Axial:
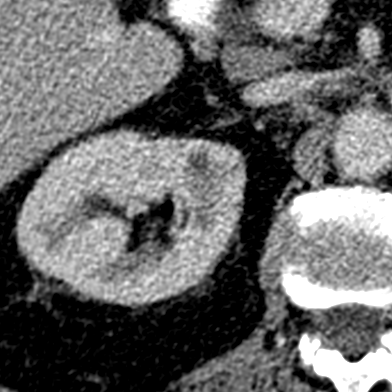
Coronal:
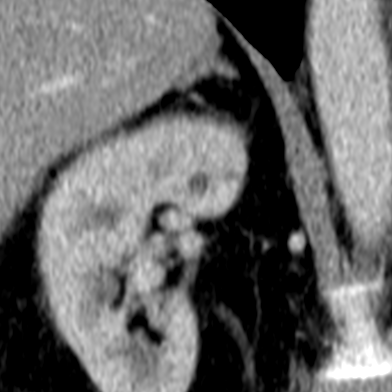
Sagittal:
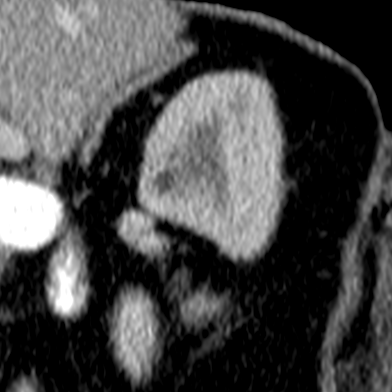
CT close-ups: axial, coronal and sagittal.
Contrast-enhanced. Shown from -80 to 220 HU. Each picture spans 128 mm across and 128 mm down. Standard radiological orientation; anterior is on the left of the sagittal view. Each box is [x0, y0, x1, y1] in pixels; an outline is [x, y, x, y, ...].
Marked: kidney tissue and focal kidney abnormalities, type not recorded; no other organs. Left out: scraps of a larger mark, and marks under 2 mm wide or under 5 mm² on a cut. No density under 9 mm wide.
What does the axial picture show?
Right kidney [14, 127, 250, 308].
- 6 by 5 mm focal lesion of the right kidney, anteromedial part, at [189, 149, 211, 171].
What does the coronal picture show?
Right kidney [36, 113, 249, 391].
- Focal lesion of the right kidney, medial part, 8 by 7 mm, at [188, 170, 214, 192].
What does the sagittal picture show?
Right kidney tissue: in three parts, outline [126, 291, 142, 291, 150, 297, 162, 332, 162, 350, 158, 365, 146, 382, 135, 382, 126, 375, 118, 362, 115, 344, 111, 337, 111, 316, 115, 310, 118, 297], outline [212, 70, 250, 70, 257, 72, 268, 86, 282, 136, 282, 161, 280, 169, 283, 176, 284, 193, 279, 209, 276, 230, 270, 238, 264, 253, 248, 263, 227, 258, 215, 247, 212, 241, 186, 228, 173, 226, 164, 219, 153, 216, 142, 207, 139, 198, 144, 145, 153, 127, 172, 99, 176, 97, 182, 89, 195, 80, 202, 79] and outline [193, 296, 216, 297, 221, 302, 221, 312, 211, 322, 208, 322, 203, 326, 200, 327, 189, 326, 182, 321, 181, 311, 182, 306, 185, 305].
- Focal lesion of the right kidney, anterior part, 9 by 6 mm, at [146, 169, 175, 192].
Axial [189, 149, 211, 171], coronal [188, 170, 214, 192] and sagittal [146, 169, 175, 192] show the same focal lesion: right kidney, anteromedial part, at the junction of the middle third and upper third, transverse 7 mm, AP 8 mm, craniocaudal 6 mm.